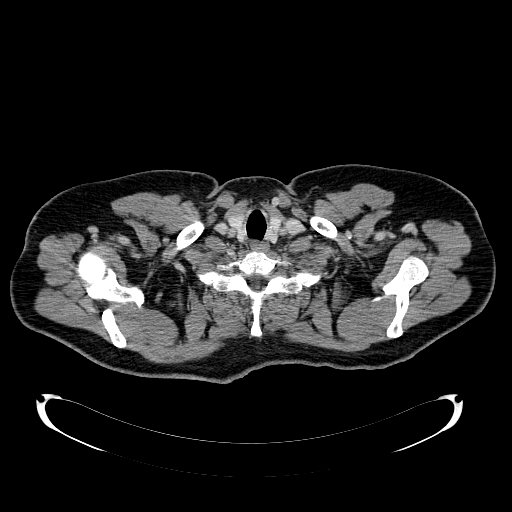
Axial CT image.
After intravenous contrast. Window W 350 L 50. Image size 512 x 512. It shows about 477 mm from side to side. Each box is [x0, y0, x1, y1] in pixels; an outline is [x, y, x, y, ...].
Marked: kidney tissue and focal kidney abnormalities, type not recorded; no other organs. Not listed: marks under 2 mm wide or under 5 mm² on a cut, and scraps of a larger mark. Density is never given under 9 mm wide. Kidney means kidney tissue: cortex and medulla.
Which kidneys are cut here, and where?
This slice is roughly 26 cm above the level of the kidneys and shows no kidney.
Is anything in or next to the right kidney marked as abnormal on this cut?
No.
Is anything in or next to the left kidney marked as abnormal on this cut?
No.